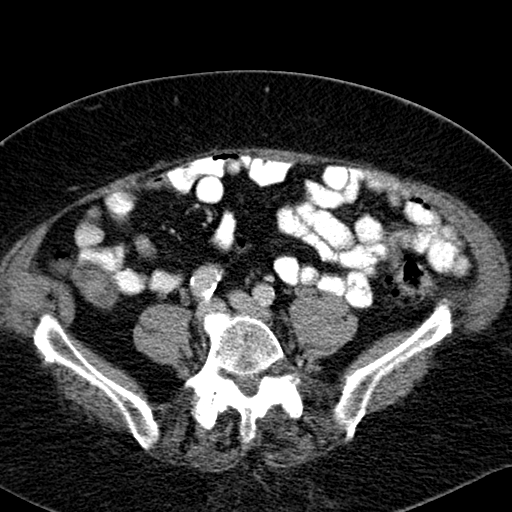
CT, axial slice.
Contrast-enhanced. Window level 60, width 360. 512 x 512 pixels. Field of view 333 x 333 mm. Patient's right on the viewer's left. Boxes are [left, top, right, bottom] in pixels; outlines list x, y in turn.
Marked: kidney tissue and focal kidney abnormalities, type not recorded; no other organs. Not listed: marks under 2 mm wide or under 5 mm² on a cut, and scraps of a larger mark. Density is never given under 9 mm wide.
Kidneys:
The slice lies below the level of the kidneys, by about 4 cm; no kidney tissue is cut.